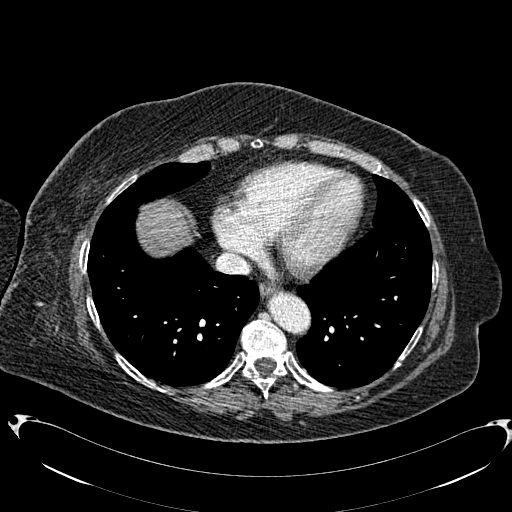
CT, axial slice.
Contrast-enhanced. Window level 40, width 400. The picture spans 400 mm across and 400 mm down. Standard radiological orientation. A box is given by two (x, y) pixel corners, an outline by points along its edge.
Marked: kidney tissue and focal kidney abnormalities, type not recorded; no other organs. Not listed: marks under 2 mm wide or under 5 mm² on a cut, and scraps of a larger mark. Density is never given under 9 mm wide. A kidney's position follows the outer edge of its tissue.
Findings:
No kidney is on this slice, which lies roughly 8 cm above the level of the kidneys.